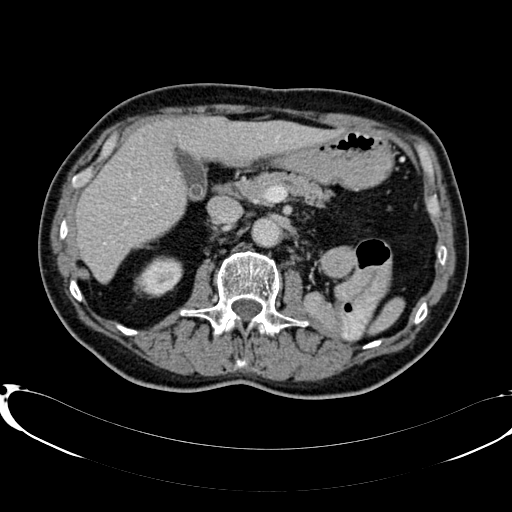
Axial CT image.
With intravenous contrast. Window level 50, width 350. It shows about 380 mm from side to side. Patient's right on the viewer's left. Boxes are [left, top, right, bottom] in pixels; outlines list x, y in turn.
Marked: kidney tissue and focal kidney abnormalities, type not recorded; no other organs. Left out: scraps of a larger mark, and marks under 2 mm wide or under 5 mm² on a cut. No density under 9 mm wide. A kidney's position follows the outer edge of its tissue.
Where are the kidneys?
Right kidney tissue: [134, 257, 184, 297], cut through its upper pole. No left kidney on this image.
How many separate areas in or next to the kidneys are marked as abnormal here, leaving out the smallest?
None.
No focal abnormality is marked in the right kidney on this image.